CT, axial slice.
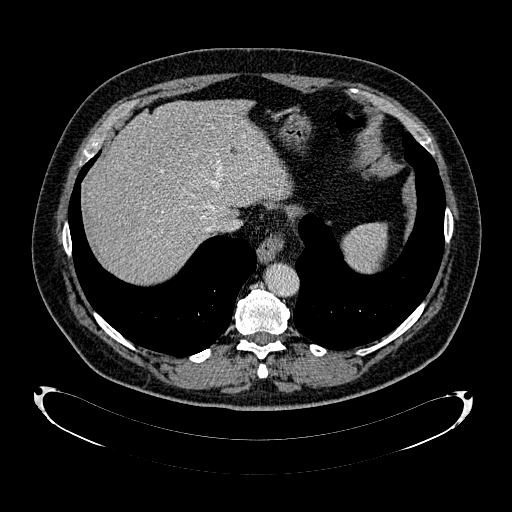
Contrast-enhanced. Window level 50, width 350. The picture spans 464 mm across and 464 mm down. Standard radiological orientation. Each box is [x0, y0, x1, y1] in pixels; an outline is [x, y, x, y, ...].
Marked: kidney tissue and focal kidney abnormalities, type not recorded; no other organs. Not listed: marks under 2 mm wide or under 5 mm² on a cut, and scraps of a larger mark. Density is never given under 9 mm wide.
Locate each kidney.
This slice is about 5 cm above the level of the kidneys and shows no kidney.
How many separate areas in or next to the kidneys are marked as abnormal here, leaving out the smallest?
None.